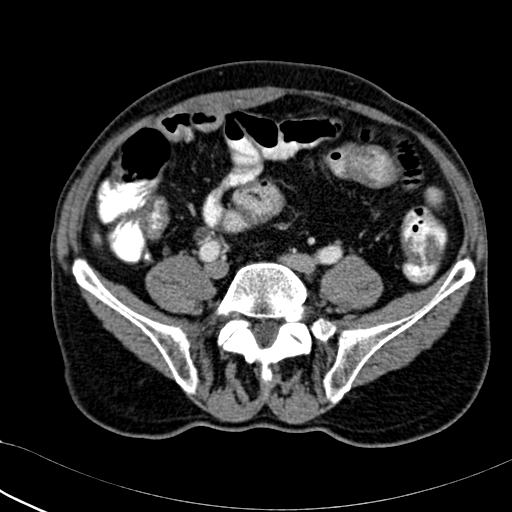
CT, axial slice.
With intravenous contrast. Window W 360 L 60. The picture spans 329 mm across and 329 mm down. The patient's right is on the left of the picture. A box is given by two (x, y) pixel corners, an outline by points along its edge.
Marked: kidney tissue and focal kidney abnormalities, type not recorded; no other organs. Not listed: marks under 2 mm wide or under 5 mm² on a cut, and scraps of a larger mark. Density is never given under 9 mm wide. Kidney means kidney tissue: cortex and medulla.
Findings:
The slice lies below the level of the kidney, by roughly 6 cm; no kidney tissue is cut.